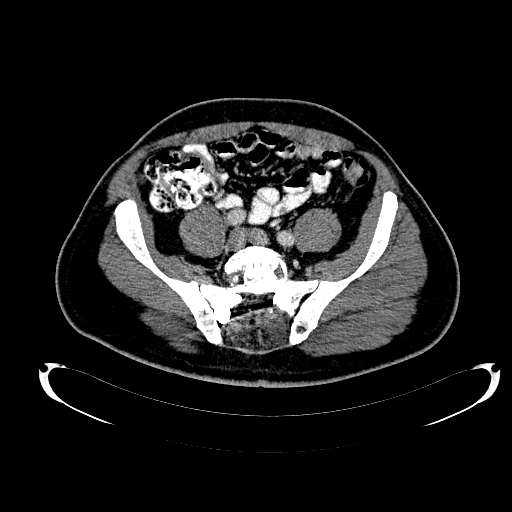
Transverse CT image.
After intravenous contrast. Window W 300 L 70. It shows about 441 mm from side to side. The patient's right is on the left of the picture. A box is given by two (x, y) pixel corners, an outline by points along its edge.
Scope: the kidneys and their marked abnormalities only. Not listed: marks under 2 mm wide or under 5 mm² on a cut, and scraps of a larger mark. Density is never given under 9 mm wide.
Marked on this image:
No kidney is on this slice, which lies roughly 7 cm below the level of the kidneys.